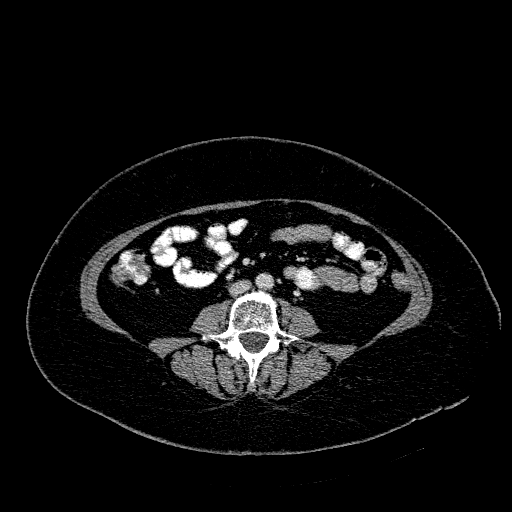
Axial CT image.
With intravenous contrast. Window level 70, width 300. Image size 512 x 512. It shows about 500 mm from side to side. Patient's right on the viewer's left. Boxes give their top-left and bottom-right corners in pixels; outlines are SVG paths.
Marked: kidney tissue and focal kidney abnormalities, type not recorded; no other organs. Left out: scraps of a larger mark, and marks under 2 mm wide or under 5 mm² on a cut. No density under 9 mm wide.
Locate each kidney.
This slice is less than 3 cm below the level of the kidneys and shows no kidney.
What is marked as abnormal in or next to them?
None.